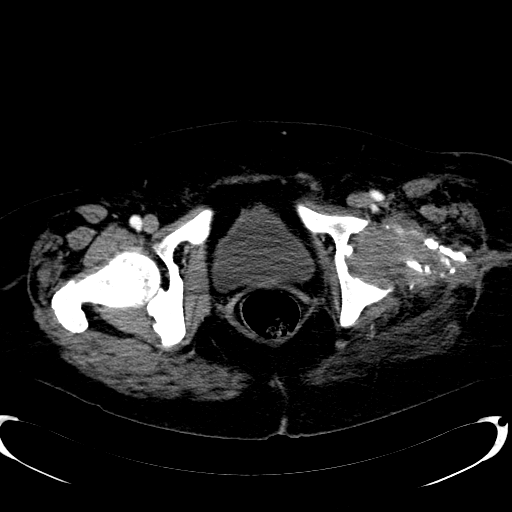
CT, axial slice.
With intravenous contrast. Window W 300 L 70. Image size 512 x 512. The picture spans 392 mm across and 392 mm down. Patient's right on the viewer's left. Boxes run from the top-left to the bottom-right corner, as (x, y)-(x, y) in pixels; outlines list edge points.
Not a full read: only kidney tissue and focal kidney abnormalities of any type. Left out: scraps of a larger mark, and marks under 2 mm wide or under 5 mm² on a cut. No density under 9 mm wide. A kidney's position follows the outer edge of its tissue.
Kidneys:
No kidney is on this slice, which lies roughly 20 cm below the level of the kidneys.